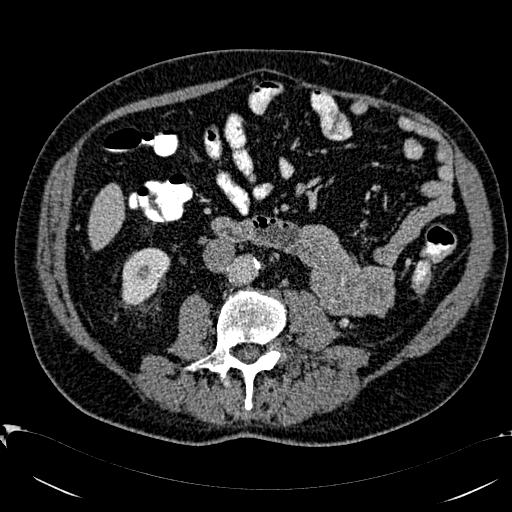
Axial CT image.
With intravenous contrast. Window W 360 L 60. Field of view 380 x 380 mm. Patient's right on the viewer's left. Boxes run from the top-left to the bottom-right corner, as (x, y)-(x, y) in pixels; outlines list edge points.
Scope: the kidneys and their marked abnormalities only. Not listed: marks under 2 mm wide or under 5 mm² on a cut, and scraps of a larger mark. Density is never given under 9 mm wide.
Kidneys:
Right kidney tissue: (119, 246)-(172, 309), at the level of its lower third. The left kidney is not seen on this cut.
The right kidney shows no marked abnormality here.